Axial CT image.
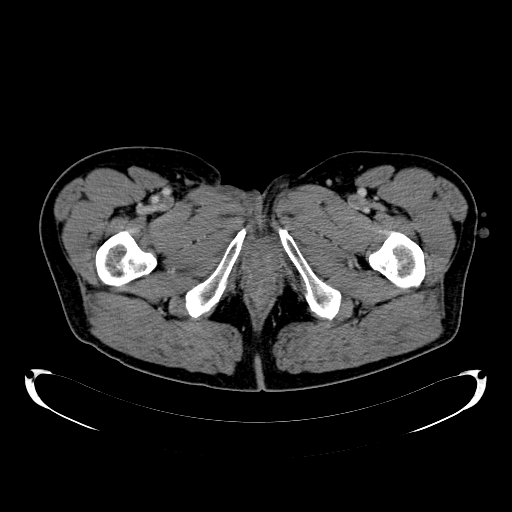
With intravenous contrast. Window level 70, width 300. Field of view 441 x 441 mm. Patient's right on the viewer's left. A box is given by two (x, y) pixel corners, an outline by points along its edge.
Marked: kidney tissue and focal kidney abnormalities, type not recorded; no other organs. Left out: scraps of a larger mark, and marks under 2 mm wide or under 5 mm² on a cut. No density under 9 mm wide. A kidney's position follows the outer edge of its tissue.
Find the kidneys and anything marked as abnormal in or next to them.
The slice lies below the level of the kidneys, by about 21 cm; no kidney tissue is cut.